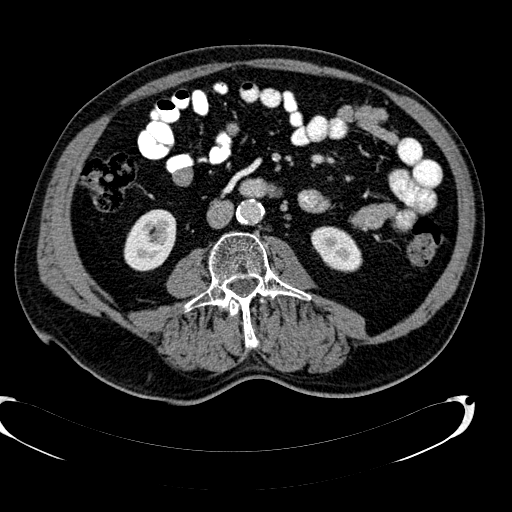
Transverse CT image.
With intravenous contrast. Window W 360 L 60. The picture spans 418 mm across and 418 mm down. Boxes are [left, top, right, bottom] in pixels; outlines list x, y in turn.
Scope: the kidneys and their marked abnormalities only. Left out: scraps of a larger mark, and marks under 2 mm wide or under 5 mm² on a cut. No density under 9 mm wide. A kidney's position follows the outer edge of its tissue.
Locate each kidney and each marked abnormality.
Right kidney tissue: outline [154, 209, 163, 209, 174, 217, 176, 222, 175, 243, 162, 265, 152, 269, 151, 271, 137, 271, 126, 262, 125, 245, 127, 236, 129, 235, 137, 220]; the slice crosses its lower pole. Left kidney tissue: outline [322, 227, 333, 227, 341, 229, 350, 235, 350, 237, 355, 241, 356, 245, 359, 247, 361, 256, 363, 257, 363, 263, 356, 271, 344, 272, 329, 267, 318, 255, 314, 246, 312, 245, 311, 236, 316, 229]; the slice crosses its lower pole.
No abnormality is recorded in either kidney on this cut.